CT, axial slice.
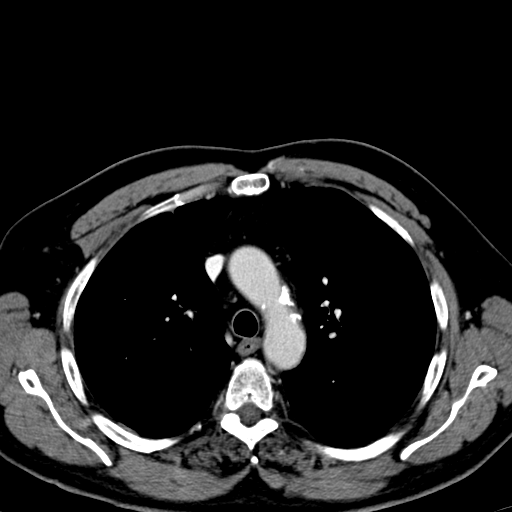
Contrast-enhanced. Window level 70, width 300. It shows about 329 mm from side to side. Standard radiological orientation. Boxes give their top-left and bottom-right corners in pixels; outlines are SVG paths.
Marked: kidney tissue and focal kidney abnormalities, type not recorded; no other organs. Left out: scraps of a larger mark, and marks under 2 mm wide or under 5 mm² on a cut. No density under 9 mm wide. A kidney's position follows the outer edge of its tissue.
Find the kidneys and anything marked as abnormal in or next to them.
No kidney is on this slice, which lies roughly 15 cm above the level of the kidneys.